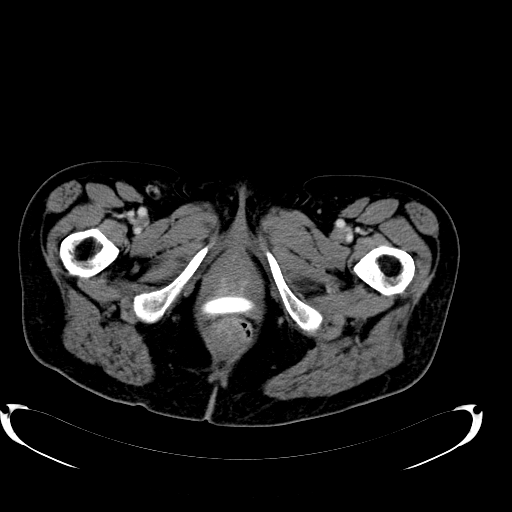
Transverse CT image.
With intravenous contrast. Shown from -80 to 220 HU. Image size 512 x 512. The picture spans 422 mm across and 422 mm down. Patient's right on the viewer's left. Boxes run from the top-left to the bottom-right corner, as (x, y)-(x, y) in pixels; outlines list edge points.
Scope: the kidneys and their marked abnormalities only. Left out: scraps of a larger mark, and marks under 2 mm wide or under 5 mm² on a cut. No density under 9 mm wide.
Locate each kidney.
The slice lies below the level of the kidneys, by about 24 cm; no kidney tissue is cut.
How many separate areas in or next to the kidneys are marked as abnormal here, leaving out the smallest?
None.